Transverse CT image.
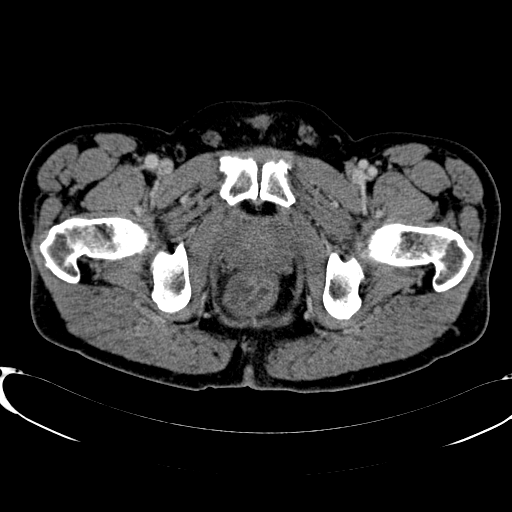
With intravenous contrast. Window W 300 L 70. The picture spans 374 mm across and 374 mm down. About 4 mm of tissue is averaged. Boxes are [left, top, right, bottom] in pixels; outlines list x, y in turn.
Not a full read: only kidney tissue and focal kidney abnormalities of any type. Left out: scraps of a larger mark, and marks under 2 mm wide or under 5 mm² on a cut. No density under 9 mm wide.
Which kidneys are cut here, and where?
This slice is roughly 21 cm below the level of the kidneys and shows no kidney.
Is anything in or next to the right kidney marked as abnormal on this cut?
No.
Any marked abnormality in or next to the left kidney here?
No.